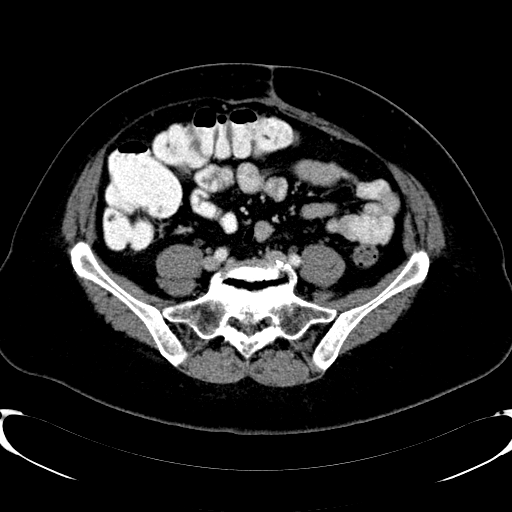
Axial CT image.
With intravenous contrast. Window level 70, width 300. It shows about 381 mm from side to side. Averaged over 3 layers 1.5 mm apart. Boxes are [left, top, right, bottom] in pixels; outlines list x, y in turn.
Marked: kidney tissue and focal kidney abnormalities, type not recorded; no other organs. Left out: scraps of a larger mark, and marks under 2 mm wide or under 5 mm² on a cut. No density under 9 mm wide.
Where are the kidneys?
The slice lies below the level of the kidneys, by roughly 5 cm; no kidney tissue is cut.
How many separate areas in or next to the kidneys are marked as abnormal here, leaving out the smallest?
None.